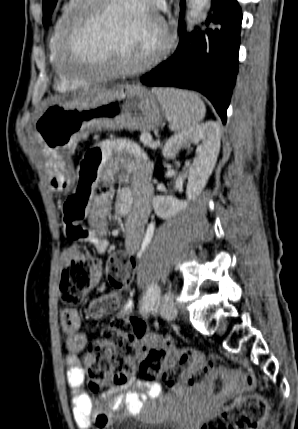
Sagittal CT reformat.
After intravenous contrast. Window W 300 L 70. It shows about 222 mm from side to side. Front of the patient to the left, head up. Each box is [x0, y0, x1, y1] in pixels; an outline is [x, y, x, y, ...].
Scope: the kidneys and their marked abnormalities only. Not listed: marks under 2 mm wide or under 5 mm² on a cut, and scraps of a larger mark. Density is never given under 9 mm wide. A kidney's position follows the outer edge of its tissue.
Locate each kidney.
The left renal parenchyma is at [150, 119, 223, 222].
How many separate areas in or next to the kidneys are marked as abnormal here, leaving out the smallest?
None.
No focal abnormality is marked in the left kidney on this image.